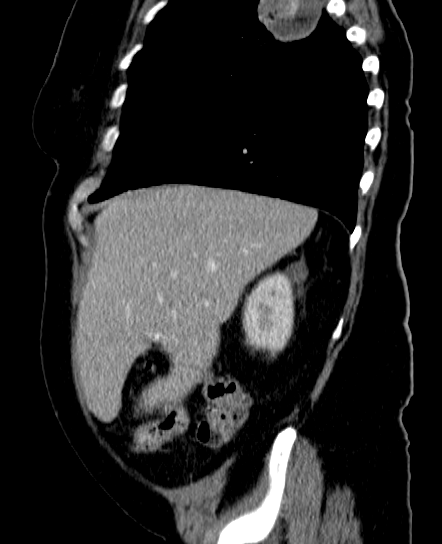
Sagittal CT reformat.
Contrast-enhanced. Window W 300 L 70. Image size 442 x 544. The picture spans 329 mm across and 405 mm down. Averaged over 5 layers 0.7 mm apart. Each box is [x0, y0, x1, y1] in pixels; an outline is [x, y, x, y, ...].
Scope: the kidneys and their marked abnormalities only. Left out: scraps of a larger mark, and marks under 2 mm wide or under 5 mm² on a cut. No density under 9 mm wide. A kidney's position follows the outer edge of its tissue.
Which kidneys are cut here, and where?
The right renal parenchyma is at [242, 272, 296, 351].
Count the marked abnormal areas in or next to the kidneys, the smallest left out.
One.
- 1.8 x 1.6 cm abnormality of the right kidney, upper pole, outline [295, 262, 304, 262, 305, 268, 307, 271, 304, 280, 301, 282, 293, 282, 291, 280, 287, 280, 287, 277, 285, 275, 286, 267]; average density 25 HU, hypodense to the adjacent parenchyma (125 HU).